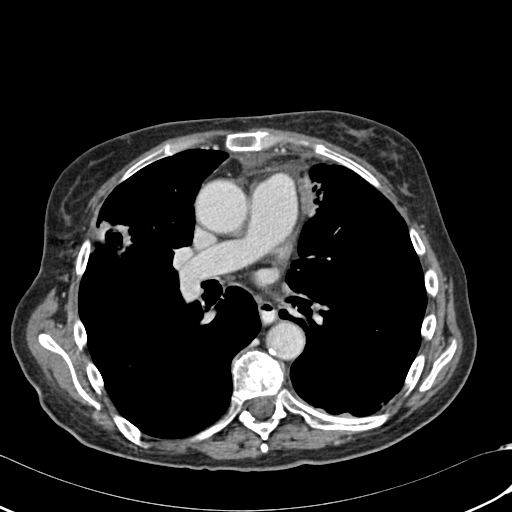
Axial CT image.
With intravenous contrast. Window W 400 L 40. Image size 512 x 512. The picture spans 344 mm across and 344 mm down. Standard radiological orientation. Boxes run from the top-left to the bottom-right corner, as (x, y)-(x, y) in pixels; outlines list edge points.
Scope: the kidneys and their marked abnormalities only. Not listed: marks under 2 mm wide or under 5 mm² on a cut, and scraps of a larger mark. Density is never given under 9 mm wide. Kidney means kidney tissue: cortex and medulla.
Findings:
The slice lies above the level of the kidneys, by about 12 cm; no kidney tissue is cut.